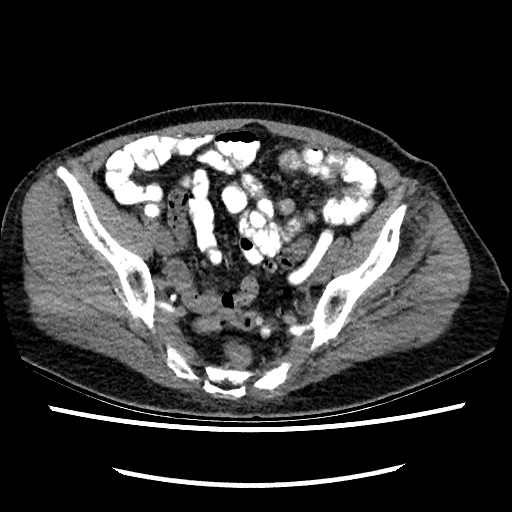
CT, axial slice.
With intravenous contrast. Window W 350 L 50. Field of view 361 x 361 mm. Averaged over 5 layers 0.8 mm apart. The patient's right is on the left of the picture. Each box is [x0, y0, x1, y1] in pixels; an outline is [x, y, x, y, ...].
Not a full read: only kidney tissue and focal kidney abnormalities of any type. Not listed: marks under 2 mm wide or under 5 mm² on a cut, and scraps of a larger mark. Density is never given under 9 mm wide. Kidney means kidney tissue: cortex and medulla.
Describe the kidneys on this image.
This slice is roughly 8 cm below the level of the kidneys and shows no kidney.